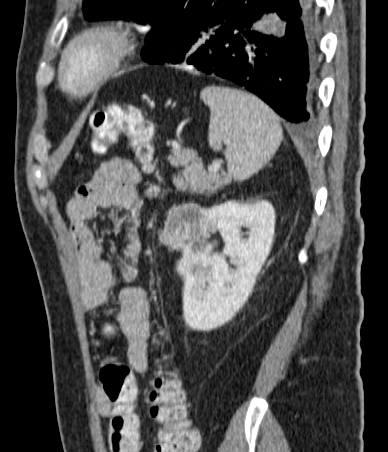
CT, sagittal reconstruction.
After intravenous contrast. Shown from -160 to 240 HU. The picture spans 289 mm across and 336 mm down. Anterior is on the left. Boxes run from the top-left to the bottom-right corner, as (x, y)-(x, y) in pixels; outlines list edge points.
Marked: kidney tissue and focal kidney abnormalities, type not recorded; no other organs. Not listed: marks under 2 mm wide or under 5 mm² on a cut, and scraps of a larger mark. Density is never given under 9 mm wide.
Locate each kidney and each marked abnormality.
Left kidney tissue: outline (260, 200) (271, 204) (274, 208) (275, 234) (274, 240) (270, 247) (269, 254) (249, 298) (234, 316) (220, 327) (211, 331) (197, 331) (193, 329) (183, 318) (185, 311) (183, 296) (184, 283) (178, 271) (184, 270) (186, 272) (189, 272) (191, 270) (199, 270) (201, 266) (193, 260) (187, 259) (189, 256) (202, 256) (204, 254) (207, 254) (212, 249) (210, 244) (213, 244) (214, 247) (217, 248) (217, 252) (220, 252) (224, 241) (224, 239) (219, 232) (214, 232) (214, 228) (208, 228) (203, 225) (205, 221) (205, 217) (203, 212) (204, 210) (216, 208) (220, 204) (225, 202) (243, 202) (246, 204) (250, 204).
- 51 by 41 mm abnormality of the left kidney, anterior part, outline (182, 204) (198, 204) (201, 206) (204, 210) (203, 212) (205, 216) (205, 222) (203, 224) (209, 228) (215, 228) (208, 230) (204, 233) (205, 234) (208, 234) (206, 237) (206, 239) (212, 248) (211, 252) (204, 256) (191, 256) (185, 259) (186, 260) (194, 260) (198, 264) (201, 264) (200, 270) (192, 270) (190, 272) (185, 272) (183, 270) (176, 270) (177, 265) (182, 261) (184, 254) (180, 250) (173, 250) (159, 240) (160, 232) (163, 230) (163, 226) (168, 218) (170, 208) (172, 206) (179, 206); about 80 HU inside, hypodense to the adjacent parenchyma (130 HU).